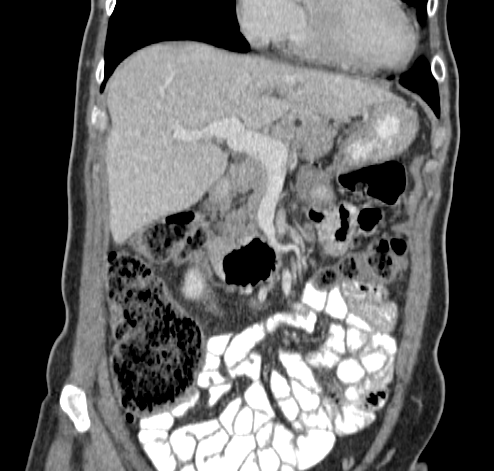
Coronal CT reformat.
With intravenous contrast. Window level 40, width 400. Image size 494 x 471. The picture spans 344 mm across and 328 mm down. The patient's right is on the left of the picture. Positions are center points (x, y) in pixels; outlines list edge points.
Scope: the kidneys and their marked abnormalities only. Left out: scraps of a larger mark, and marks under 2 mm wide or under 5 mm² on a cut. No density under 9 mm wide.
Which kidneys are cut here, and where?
Right kidney tissue: outline (192, 272) (198, 273) (201, 276) (202, 280) (204, 282) (204, 294) (200, 299) (189, 299) (184, 294) (184, 286) (186, 278) (188, 276) (188, 274). The left kidney is not seen on this cut.
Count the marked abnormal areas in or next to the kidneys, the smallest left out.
None.
No focal abnormality is marked in the right kidney on this image.